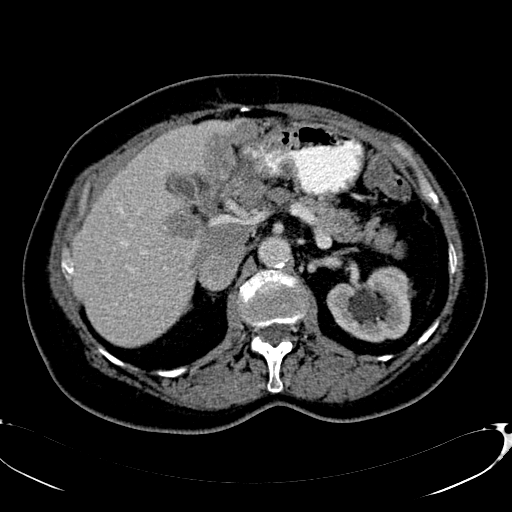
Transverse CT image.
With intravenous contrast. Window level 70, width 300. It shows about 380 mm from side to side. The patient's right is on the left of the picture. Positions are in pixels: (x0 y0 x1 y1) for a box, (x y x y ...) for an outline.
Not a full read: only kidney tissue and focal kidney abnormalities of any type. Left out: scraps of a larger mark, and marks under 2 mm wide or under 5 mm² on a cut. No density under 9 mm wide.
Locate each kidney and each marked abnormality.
No right kidney on this image. The left renal parenchyma is at (325 266 413 345).
No focal lesion is recorded in the left kidney on this cut.